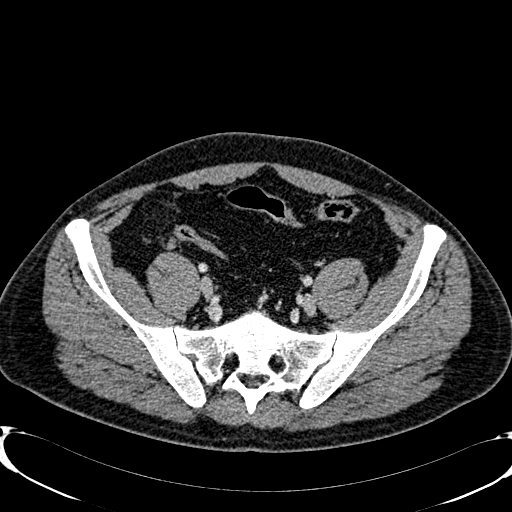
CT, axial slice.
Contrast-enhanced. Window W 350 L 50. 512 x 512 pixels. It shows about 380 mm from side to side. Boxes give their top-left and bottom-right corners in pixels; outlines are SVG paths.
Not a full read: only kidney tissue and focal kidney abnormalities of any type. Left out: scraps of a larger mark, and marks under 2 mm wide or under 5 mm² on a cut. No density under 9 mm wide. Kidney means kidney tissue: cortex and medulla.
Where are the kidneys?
This slice is about 13 cm below the level of the kidneys and shows no kidney.
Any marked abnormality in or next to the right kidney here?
No.
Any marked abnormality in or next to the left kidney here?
No.